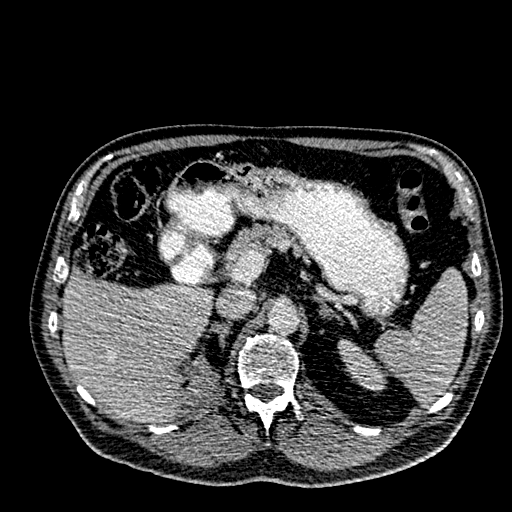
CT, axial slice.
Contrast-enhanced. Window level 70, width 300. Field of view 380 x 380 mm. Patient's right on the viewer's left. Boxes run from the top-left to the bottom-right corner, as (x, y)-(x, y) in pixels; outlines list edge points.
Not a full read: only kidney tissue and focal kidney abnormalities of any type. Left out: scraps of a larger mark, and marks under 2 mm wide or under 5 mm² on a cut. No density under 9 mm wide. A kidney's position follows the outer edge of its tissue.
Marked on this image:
No right kidney on this image. Left kidney tissue: outline (344, 340) (359, 347) (378, 367) (385, 381) (385, 384) (380, 390) (373, 391) (366, 389) (351, 376) (346, 362) (340, 352) (340, 343), cut through its upper pole.
The left kidney shows no marked focal lesion here.